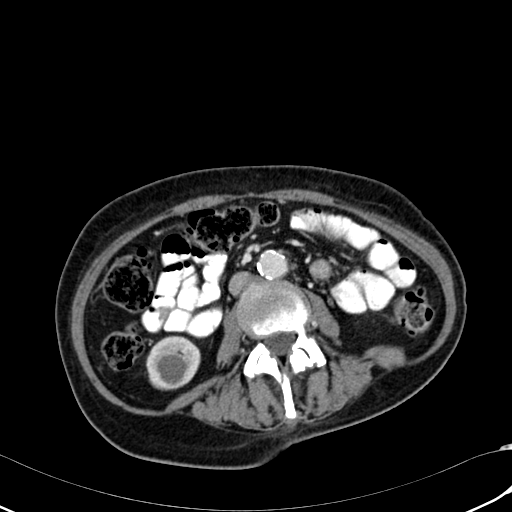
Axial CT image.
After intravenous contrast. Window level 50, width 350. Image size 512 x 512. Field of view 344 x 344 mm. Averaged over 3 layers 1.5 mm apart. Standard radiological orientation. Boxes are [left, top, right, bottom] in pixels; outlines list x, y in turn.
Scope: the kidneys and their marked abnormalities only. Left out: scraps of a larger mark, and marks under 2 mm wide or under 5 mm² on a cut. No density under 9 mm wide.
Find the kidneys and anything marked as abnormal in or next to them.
Right kidney [144, 335, 201, 392], cut through its lower third. The left kidney ends at about this level.
Abnormality of the right kidney, 19 by 18 mm, at [157, 355, 186, 385]; mean about 20 HU, darker than the nearby kidney tissue (about 115 HU).